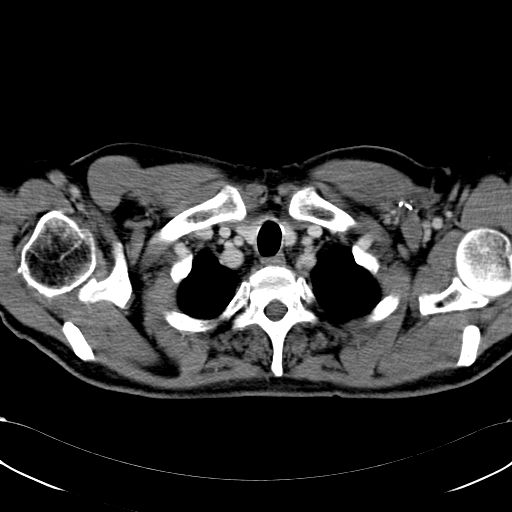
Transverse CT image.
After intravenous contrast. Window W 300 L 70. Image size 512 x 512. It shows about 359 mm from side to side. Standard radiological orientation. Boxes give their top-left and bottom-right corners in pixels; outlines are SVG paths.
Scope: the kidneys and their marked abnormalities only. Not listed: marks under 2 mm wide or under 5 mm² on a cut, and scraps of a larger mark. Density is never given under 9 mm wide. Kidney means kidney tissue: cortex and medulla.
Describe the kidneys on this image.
The slice lies above the level of the kidneys, by roughly 27 cm; no kidney tissue is cut.